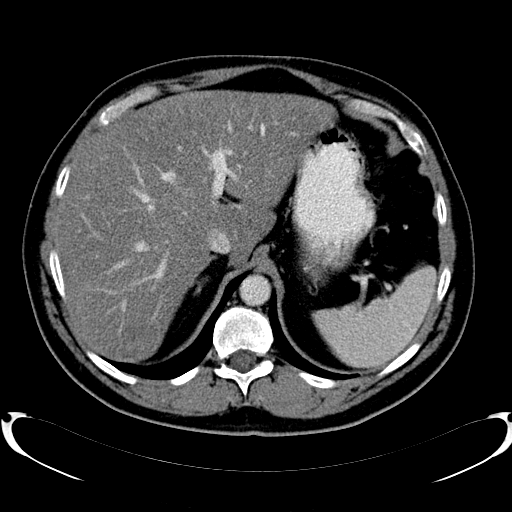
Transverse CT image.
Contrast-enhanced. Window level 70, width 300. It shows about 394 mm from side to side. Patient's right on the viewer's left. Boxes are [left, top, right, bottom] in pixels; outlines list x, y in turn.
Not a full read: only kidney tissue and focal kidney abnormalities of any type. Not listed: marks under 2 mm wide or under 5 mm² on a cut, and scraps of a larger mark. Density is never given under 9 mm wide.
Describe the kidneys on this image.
The slice lies above the level of the kidneys, by less than 3 cm; no kidney tissue is cut.